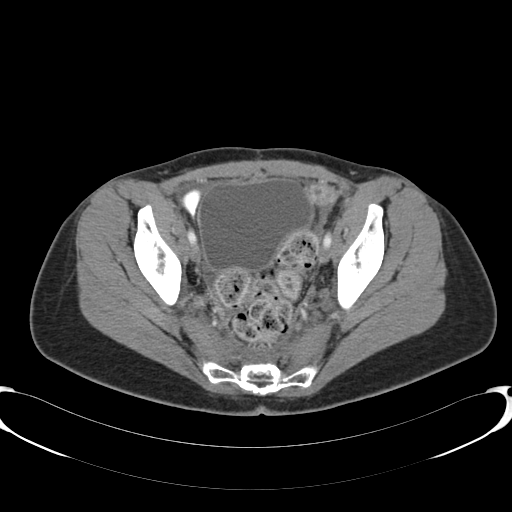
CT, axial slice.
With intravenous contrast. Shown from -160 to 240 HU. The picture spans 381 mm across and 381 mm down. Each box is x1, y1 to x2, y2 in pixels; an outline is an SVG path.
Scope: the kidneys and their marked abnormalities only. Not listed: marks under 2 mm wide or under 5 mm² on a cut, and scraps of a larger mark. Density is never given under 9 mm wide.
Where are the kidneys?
No kidney is on this slice, which lies roughly 11 cm below the level of the kidneys.
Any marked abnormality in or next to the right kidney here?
No.
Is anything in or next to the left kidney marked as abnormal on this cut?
No.